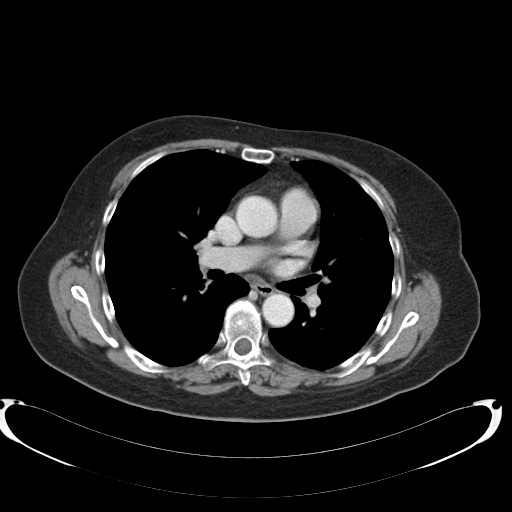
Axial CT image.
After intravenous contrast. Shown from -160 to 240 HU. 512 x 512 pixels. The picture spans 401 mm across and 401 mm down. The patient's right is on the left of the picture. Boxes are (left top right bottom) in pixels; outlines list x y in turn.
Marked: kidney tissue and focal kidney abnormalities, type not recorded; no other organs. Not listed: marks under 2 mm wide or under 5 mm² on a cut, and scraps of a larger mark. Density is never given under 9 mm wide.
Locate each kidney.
The slice lies above the level of the kidneys, by about 13 cm; no kidney tissue is cut.
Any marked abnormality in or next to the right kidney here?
No.
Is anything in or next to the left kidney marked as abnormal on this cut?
No.